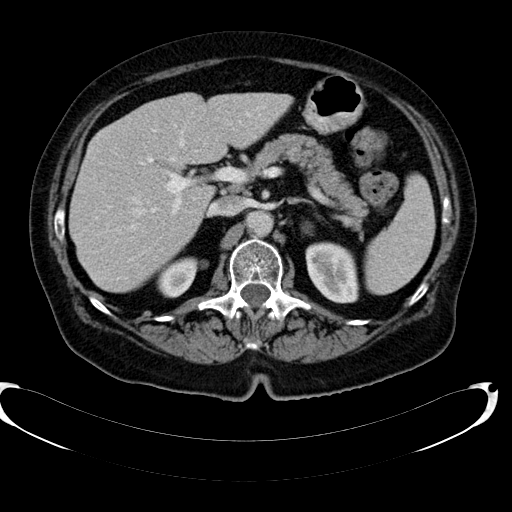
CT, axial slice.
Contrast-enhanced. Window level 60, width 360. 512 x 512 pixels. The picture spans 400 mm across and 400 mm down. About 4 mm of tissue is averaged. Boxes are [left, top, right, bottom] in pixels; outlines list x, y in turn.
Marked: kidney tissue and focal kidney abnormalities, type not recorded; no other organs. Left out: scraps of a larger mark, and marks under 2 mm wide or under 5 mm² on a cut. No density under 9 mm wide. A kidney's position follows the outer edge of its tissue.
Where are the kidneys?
Right kidney [155, 257, 200, 299]; the slice crosses its upper pole. Left kidney [304, 241, 360, 305], at the level of its upper pole.
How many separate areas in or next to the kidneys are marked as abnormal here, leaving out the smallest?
Two.
- 10 mm lesion of the right kidney, anteromedial part, at [196, 259, 210, 270].
- Left renal lesion, at [312, 258, 318, 264]; under 5 mm on this cut.